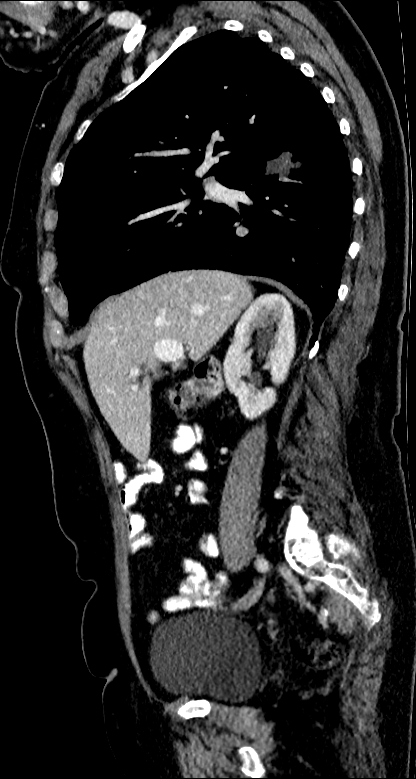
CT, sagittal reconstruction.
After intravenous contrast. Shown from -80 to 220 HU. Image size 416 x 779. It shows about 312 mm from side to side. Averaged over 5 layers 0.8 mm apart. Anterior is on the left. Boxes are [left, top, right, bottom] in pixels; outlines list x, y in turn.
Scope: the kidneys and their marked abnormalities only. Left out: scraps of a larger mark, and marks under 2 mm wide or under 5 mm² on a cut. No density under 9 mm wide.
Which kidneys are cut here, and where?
The right renal parenchyma is at [221, 291, 298, 422].
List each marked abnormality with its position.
No focal lesion is recorded in the right kidney on this cut.